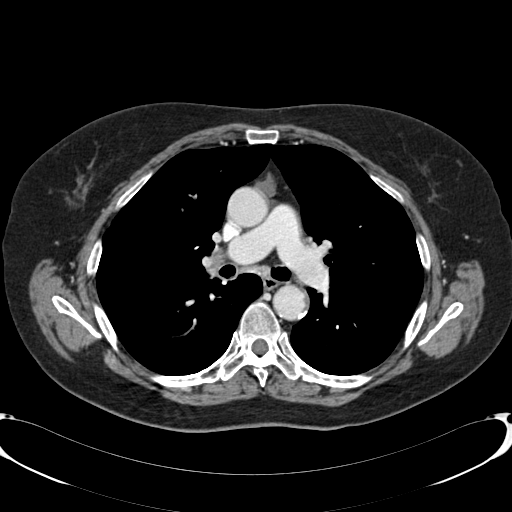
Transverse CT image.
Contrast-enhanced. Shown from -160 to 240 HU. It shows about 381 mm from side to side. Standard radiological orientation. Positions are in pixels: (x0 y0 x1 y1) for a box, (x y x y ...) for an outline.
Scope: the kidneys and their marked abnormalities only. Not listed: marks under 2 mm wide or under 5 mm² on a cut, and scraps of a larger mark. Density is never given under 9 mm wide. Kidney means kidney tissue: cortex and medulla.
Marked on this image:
This slice is roughly 15 cm above the level of the kidney and shows no kidney.